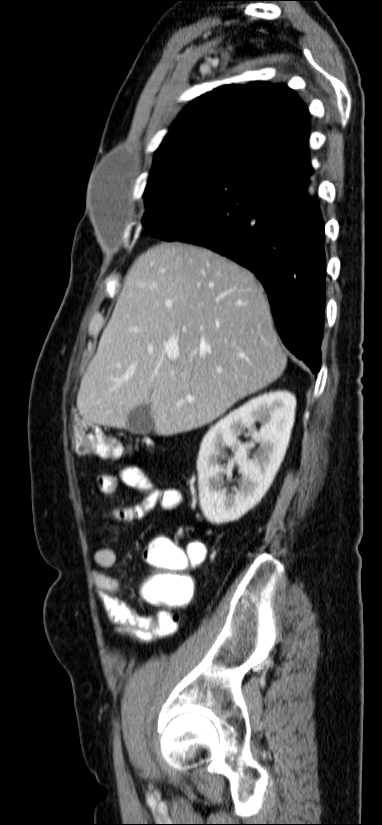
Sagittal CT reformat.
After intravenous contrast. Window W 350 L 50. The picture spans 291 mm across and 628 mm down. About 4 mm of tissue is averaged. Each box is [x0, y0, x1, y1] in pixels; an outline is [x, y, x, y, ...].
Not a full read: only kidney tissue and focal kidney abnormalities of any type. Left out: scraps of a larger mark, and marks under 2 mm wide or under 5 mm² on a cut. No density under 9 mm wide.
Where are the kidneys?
The right renal parenchyma is at [195, 389, 299, 526].
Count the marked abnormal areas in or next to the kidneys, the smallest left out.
None.
The right kidney shows no marked focal lesion here.